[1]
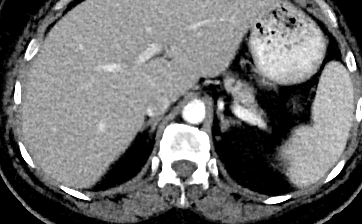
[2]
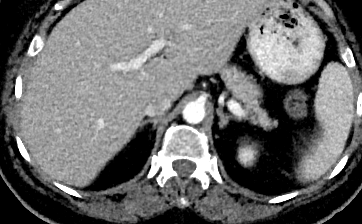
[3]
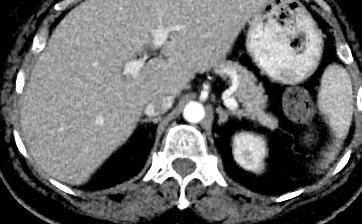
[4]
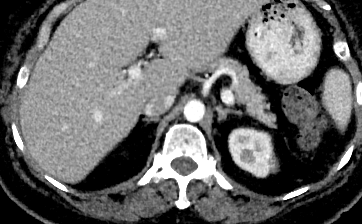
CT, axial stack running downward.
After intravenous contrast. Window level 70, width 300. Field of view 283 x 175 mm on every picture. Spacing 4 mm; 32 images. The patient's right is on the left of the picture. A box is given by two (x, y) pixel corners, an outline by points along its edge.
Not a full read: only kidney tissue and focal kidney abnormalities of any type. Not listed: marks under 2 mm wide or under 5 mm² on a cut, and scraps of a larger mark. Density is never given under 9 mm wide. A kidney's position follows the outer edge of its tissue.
The left kidney comes into view on image 2. On image 2, left kidney (235, 141)-(260, 168). Images 1 to 4: no focal lesion recorded.
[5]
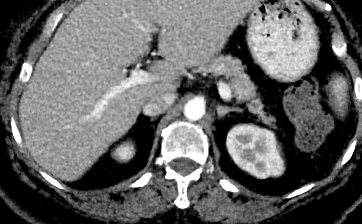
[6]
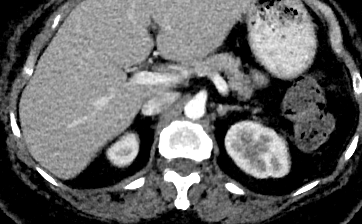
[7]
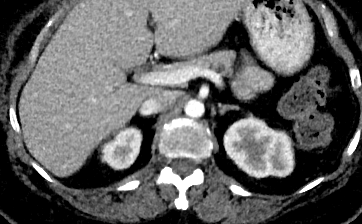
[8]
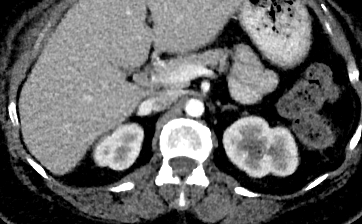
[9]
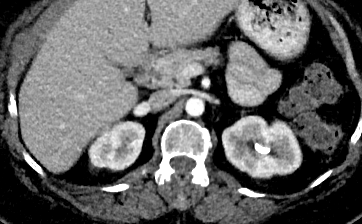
Right kidney: first seen on image 5. Image 8: right kidney (92, 122)-(145, 172) and left kidney (221, 114)-(300, 180). Images 5 to 9: no focal lesion recorded.
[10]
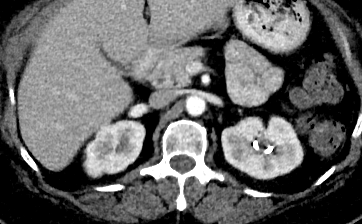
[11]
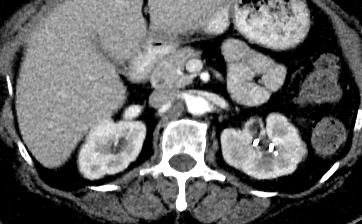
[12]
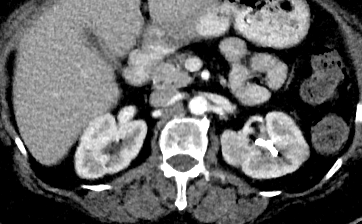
On image 10, right kidney (82, 118)-(147, 179) and left kidney (219, 114)-(305, 181). No focal lesion is marked on images 10 to 12.
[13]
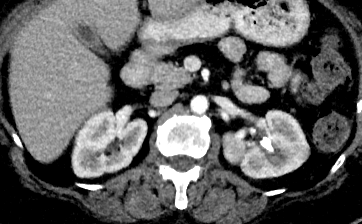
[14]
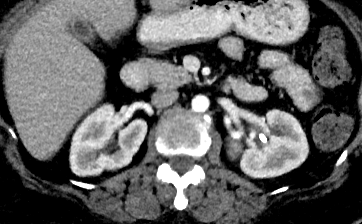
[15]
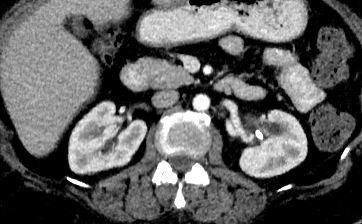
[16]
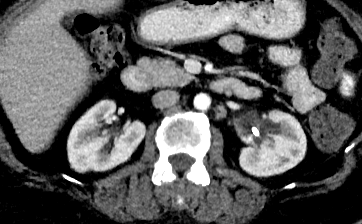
Image 16: right kidney (65, 98)-(147, 175) and left kidney (238, 108)-(309, 179). Images 13 to 16: no focal lesion recorded.
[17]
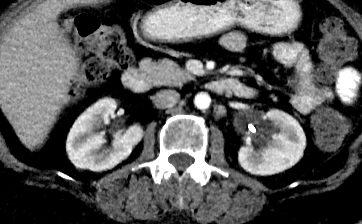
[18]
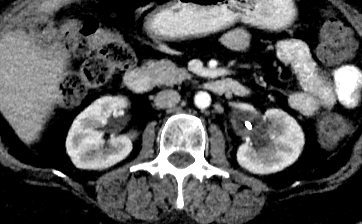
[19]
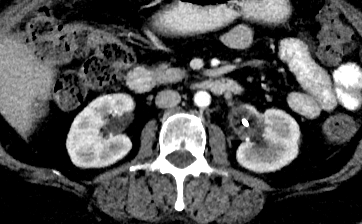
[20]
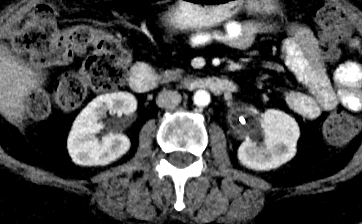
On image 18, right kidney (64, 94)-(138, 171) and left kidney (235, 107)-(306, 176). No focal lesion is marked on images 17 to 20.
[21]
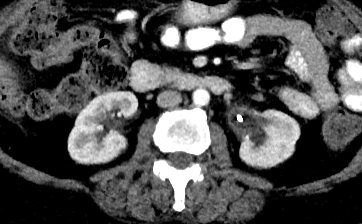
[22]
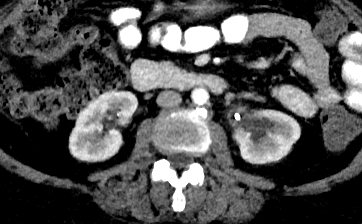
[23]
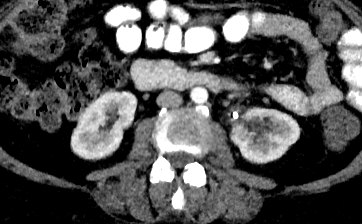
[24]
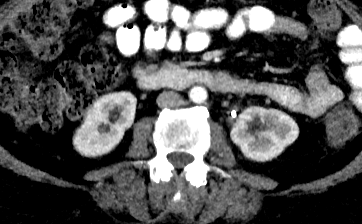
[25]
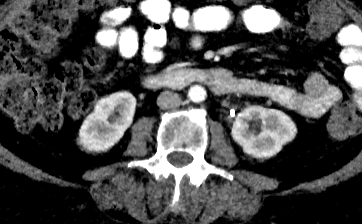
Image 25: right kidney (75, 90)-(138, 154) and left kidney (229, 104)-(298, 161). No focal lesion is marked on images 21 to 25.
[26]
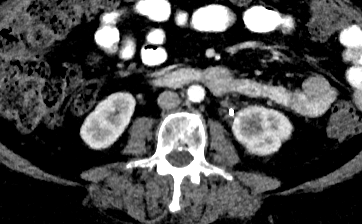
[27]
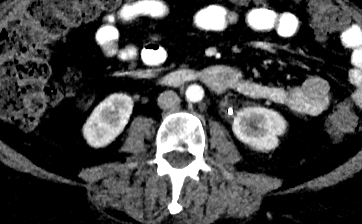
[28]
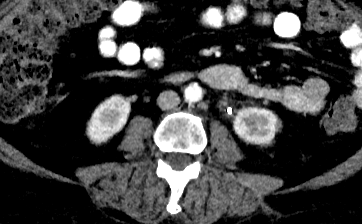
On image 28, right kidney (86, 93)-(133, 145) and left kidney (230, 106)-(283, 148). No focal lesion is marked on images 26 to 28.
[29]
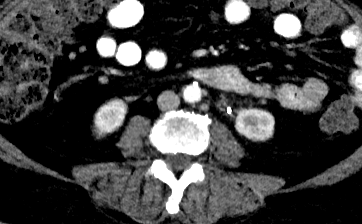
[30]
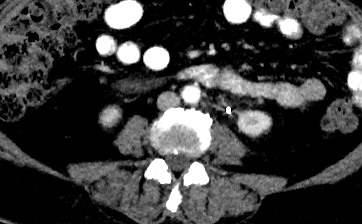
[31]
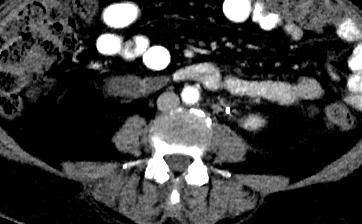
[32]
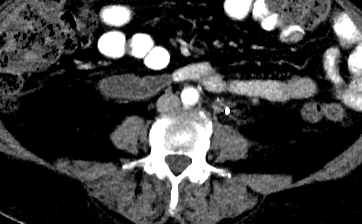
Image 31: left kidney (239, 112)-(268, 133). Images 29 to 32: no focal lesion recorded. Right kidney: last seen on image 30. The left kidney ends on image 31.
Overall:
The right kidney measures about 11 cm from pole to pole (tissue volume about 150 mL), with no marked focal lesions.
The left kidney measures about 12.5 cm from pole to pole (tissue volume about 170 mL), with no marked focal lesions.